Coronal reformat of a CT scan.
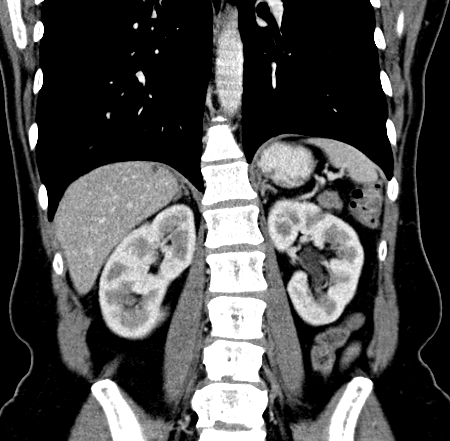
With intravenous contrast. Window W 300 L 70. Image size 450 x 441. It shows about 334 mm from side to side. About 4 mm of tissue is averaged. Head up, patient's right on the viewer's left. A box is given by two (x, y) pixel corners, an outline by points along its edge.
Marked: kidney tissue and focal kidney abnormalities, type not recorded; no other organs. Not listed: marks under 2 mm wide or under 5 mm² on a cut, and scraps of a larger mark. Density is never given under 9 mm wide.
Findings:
Right kidney tissue: (97, 203)-(197, 341). Left kidney (267, 199)-(365, 327).
No focal abnormality is marked in either kidney on this image.